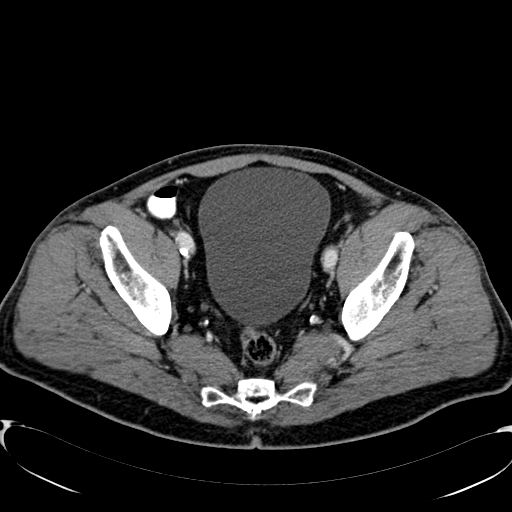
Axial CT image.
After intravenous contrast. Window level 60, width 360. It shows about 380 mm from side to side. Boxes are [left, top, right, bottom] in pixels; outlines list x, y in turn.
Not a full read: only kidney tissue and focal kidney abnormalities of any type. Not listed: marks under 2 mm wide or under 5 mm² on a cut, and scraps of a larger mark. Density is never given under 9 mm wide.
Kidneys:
No kidney is on this slice, which lies roughly 13 cm below the level of the kidney.